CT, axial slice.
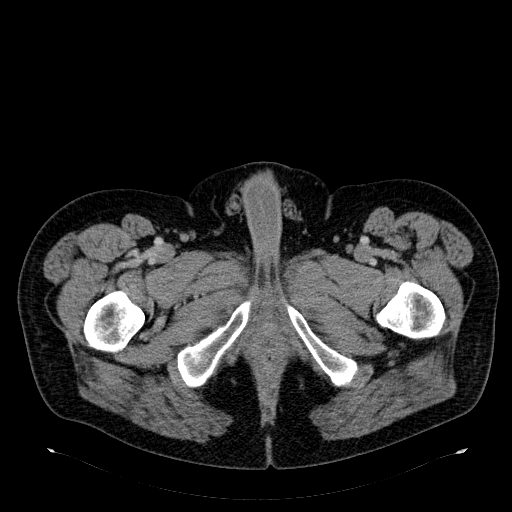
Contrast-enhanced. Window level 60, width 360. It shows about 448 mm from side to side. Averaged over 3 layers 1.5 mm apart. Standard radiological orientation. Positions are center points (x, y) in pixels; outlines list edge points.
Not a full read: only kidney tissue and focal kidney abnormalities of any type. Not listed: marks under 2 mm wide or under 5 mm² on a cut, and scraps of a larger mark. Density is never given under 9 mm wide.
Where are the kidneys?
This slice is about 27 cm below the level of the kidneys and shows no kidney.
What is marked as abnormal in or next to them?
None.